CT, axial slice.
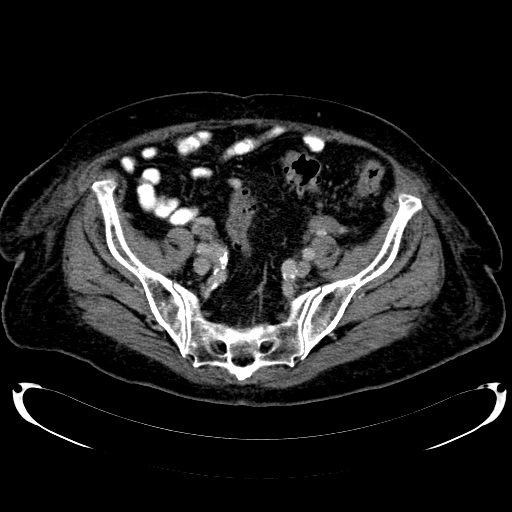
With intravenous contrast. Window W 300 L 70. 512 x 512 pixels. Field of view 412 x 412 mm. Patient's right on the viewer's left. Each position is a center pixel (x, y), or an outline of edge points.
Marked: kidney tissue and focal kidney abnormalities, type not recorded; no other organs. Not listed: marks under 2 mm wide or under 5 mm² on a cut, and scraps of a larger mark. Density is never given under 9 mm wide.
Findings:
This slice is about 9 cm below the level of the kidneys and shows no kidney.